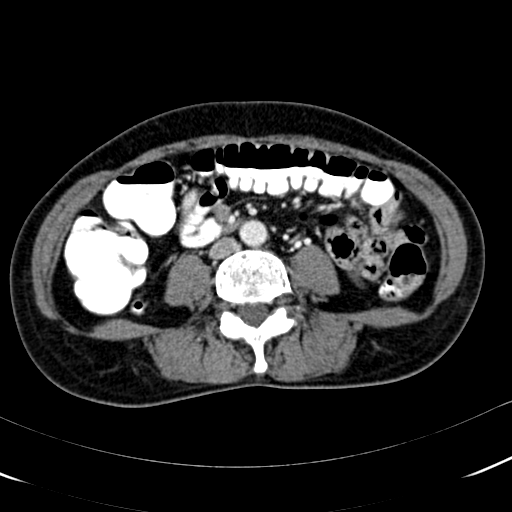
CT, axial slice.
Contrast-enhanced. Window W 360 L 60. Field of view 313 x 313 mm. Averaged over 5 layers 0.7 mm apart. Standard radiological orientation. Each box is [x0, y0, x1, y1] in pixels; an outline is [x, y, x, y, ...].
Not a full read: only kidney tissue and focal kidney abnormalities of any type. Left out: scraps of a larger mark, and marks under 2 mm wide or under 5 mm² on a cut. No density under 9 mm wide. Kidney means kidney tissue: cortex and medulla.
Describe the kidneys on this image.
The slice lies below the level of the kidneys, by roughly 3 cm; no kidney tissue is cut.